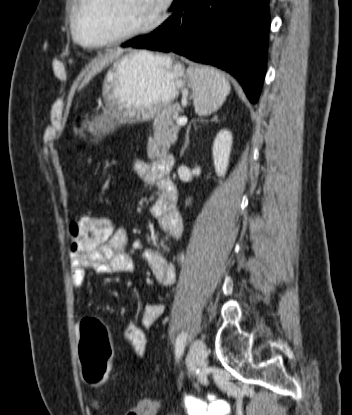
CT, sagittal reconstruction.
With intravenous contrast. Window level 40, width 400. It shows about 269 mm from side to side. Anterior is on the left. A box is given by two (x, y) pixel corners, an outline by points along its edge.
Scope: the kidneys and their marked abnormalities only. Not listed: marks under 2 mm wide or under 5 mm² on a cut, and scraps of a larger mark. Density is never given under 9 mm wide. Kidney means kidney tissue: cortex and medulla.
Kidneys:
Left kidney tissue: (210, 128)-(234, 179).
The left kidney shows no marked abnormality here.